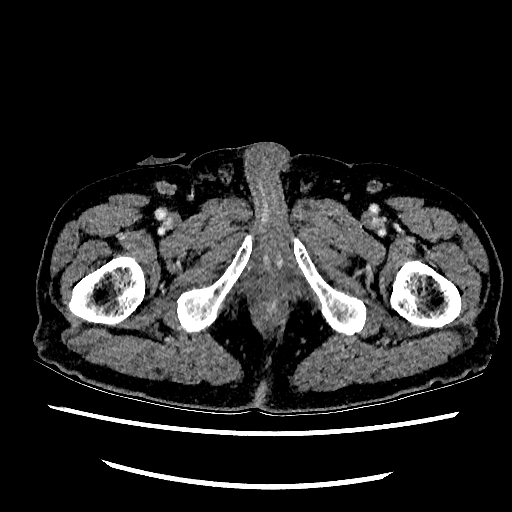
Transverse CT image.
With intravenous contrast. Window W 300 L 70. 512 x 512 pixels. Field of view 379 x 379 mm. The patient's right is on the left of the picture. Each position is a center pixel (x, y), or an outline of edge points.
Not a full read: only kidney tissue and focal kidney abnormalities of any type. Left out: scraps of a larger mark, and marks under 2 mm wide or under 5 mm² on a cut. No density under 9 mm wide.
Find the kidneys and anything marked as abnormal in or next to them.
This slice is roughly 23 cm below the level of the kidneys and shows no kidney.